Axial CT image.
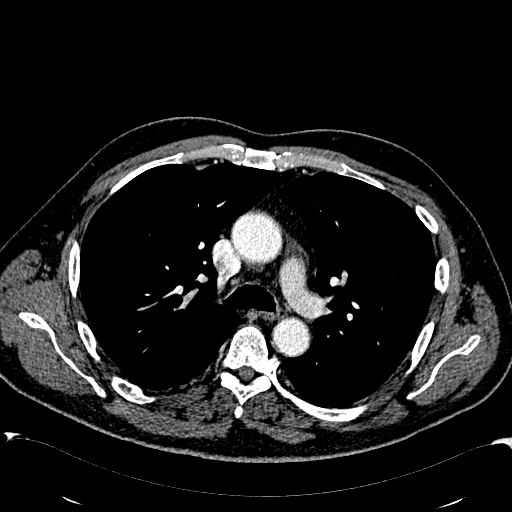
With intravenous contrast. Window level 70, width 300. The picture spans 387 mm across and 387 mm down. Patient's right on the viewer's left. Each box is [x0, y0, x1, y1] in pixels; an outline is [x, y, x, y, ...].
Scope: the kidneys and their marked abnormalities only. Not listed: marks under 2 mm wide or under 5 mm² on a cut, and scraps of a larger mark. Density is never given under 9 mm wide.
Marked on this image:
This slice is roughly 16 cm above the level of the kidneys and shows no kidney.